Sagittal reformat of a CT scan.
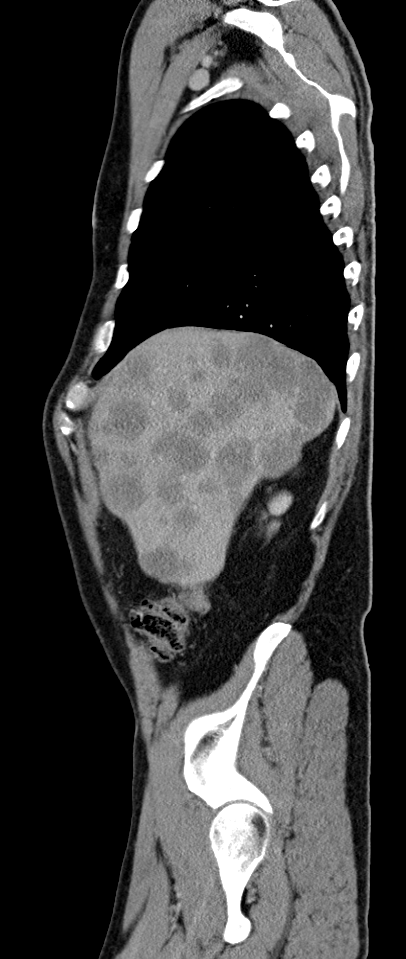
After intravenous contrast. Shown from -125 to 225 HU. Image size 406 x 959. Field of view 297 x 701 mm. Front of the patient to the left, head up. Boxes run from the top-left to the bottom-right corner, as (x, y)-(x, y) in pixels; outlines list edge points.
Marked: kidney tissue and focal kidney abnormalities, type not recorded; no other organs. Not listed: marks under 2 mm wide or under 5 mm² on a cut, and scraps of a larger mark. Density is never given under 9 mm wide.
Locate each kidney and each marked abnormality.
Right kidney tissue: (268, 492)-(293, 516).
No abnormality is recorded in the right kidney on this cut.